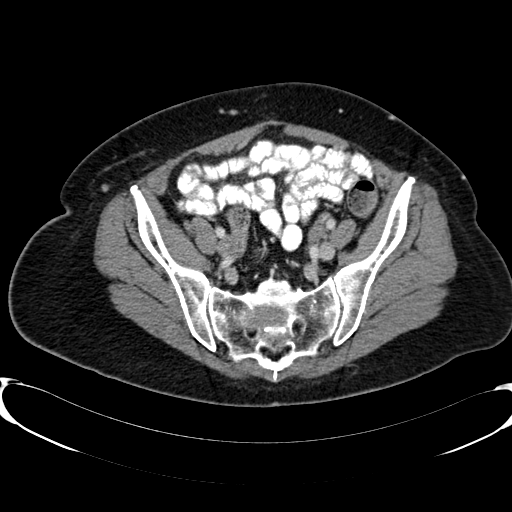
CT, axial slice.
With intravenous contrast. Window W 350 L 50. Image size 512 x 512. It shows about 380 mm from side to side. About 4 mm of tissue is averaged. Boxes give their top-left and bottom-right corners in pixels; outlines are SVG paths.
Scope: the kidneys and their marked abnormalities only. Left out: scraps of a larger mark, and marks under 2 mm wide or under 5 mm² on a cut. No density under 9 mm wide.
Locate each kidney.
This slice is about 9 cm below the level of the kidneys and shows no kidney.
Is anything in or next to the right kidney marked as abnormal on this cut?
No.
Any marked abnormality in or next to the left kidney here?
No.